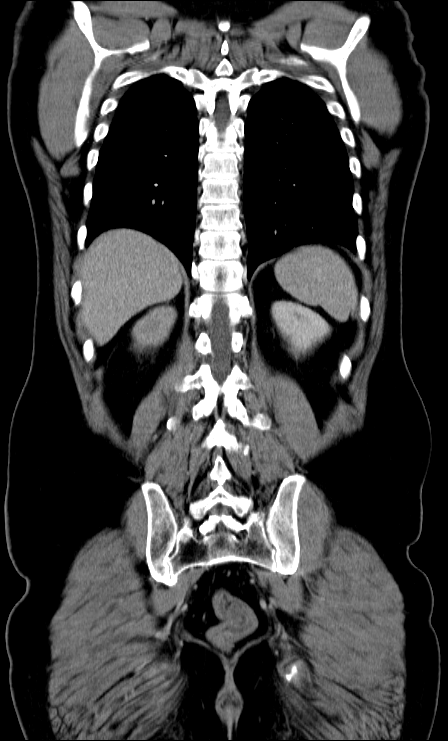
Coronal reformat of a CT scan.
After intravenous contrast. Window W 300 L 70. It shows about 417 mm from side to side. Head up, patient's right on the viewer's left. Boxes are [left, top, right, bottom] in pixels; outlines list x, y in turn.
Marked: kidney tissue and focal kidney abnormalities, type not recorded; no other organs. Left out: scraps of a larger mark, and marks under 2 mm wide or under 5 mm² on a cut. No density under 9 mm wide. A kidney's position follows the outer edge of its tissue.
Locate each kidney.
The right renal parenchyma is at [130, 304, 178, 350]. The left renal parenchyma is at [270, 299, 331, 353].
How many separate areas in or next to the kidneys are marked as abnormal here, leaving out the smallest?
None.
No focal abnormality is marked in either kidney on this image.